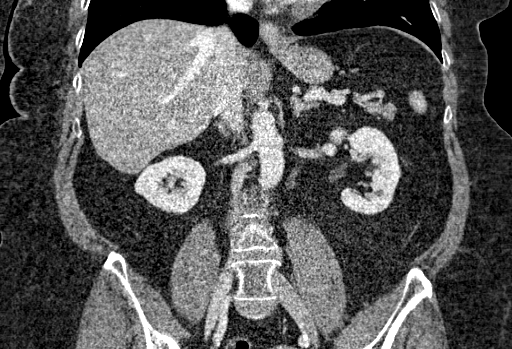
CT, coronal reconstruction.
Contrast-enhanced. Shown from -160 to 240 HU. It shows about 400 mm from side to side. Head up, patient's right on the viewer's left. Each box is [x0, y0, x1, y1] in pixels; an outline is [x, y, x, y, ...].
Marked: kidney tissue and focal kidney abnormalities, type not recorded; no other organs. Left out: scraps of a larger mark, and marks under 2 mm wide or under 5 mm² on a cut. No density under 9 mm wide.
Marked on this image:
Right kidney tissue: [135, 153, 207, 214]. Left kidney tissue: in two parts, [329, 128, 346, 146] and outline [362, 127, 375, 128, 387, 137, 397, 154, 400, 171, 400, 177, 396, 189, 394, 191, 392, 201, 387, 208, 377, 214, 357, 213, 348, 208, 342, 200, 342, 193, 346, 189, 355, 191, 362, 196, 364, 196, 373, 190, 372, 173, 378, 167, 372, 162, 371, 158, 368, 155, 361, 154, 349, 142, 349, 138].
Focal abnormality of the left kidney, lower pole, 0.6 x 0.6 cm, at [375, 189, 384, 198].
No focal abnormality is recorded in the right kidney on this cut.